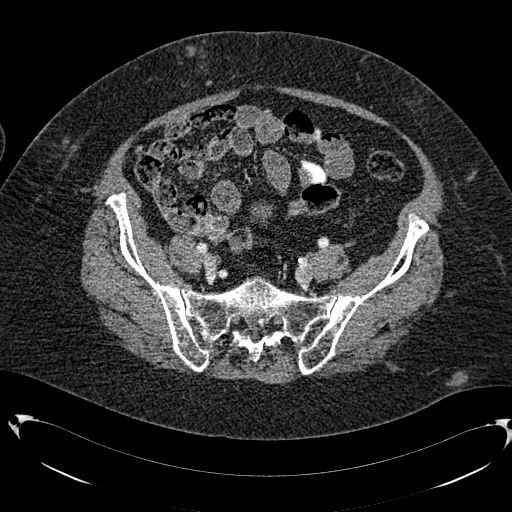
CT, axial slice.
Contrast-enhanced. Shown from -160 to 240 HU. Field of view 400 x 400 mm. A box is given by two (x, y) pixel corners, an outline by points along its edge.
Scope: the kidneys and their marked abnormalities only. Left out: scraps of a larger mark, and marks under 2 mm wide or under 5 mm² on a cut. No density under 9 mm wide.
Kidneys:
The slice lies below the level of the kidneys, by roughly 6 cm; no kidney tissue is cut.